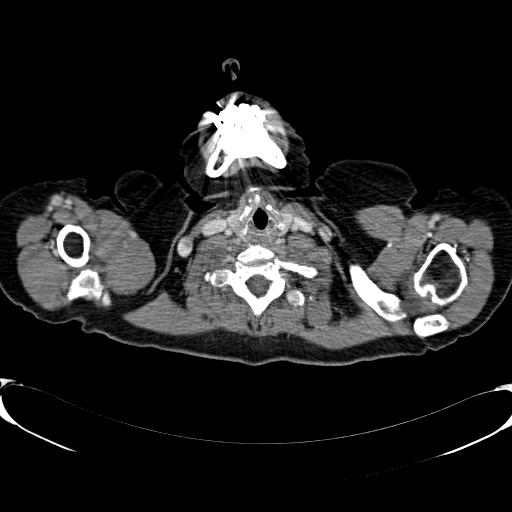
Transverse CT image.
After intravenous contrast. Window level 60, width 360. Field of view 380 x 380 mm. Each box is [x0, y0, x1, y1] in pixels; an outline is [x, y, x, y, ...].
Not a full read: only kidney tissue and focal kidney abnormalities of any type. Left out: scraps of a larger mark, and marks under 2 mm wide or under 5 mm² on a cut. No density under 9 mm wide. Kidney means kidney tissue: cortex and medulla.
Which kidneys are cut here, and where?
The slice lies above the level of the kidneys, by roughly 21 cm; no kidney tissue is cut.
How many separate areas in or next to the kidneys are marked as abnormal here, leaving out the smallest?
None.